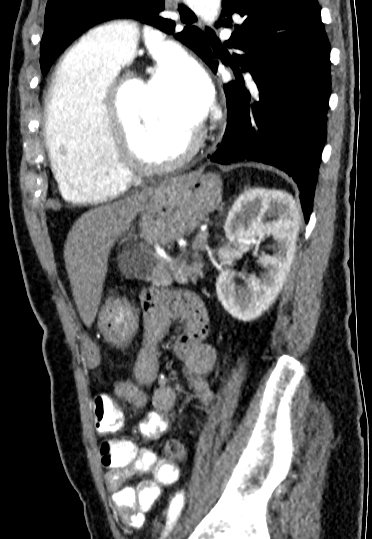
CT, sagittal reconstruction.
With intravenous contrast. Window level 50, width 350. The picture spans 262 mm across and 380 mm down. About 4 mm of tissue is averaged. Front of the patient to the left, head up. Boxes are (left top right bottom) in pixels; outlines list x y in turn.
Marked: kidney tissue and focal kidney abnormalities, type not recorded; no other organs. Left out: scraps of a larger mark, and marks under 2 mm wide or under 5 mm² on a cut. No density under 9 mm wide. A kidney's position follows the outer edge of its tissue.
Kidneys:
Left kidney tissue: outline (250 189 272 189 281 190 288 193 297 205 298 235 294 259 286 273 286 277 276 299 260 314 258 318 245 321 232 315 224 306 217 293 217 281 223 272 237 275 254 274 260 278 266 270 259 264 259 256 270 256 275 252 273 248 273 243 275 241 271 236 251 235 243 238 238 242 229 242 226 238 224 229 225 220 239 196 243 192).
No focal abnormality is marked in the left kidney on this image.